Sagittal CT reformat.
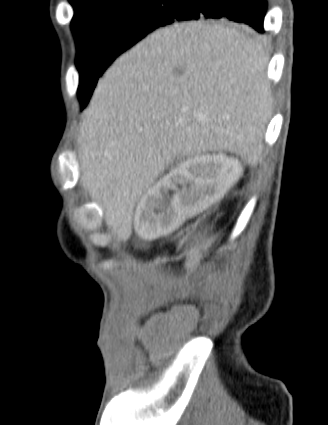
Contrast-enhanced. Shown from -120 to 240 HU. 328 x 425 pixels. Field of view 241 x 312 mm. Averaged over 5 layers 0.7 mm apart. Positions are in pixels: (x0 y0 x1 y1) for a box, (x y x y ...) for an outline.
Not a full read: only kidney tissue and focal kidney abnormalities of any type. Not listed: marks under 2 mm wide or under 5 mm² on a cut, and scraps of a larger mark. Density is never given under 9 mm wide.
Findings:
Right kidney (131 152 247 247).